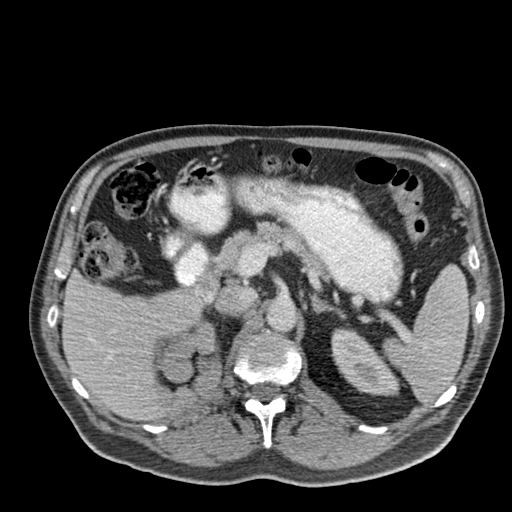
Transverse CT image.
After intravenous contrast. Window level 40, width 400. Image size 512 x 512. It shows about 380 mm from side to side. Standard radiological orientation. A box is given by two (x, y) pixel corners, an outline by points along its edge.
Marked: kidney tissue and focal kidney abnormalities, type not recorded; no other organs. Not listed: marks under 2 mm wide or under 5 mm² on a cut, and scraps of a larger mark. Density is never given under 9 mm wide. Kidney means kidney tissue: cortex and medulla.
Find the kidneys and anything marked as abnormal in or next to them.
The right kidney ends at about this level. Left kidney tissue: outline (337, 329) (346, 329) (358, 333) (370, 344) (374, 351) (387, 365) (394, 377) (396, 378) (398, 383) (398, 390) (396, 393) (389, 395) (368, 394) (361, 392) (347, 380) (339, 369) (333, 355) (332, 337) (333, 333); the slice crosses its upper pole.
No focal abnormality is recorded in the left kidney on this cut.